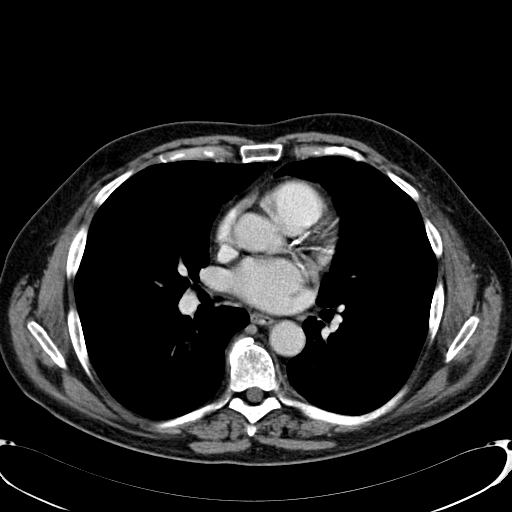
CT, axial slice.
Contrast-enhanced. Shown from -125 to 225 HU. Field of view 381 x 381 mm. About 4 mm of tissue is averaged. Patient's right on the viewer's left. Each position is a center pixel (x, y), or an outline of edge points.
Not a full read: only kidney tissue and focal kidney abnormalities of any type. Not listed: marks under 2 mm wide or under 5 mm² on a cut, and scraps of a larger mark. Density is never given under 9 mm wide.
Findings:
The slice lies above the level of the kidneys, by about 15 cm; no kidney tissue is cut.